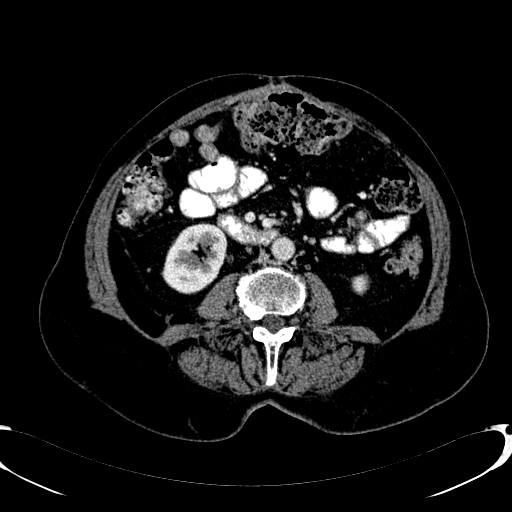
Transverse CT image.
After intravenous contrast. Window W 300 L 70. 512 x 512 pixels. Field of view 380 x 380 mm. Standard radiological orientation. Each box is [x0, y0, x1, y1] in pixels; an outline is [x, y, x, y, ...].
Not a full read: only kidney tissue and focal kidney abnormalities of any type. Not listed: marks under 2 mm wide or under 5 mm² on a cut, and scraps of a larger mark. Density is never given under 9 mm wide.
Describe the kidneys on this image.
The right renal parenchyma is at [163, 222, 228, 295]. Left kidney [350, 273, 371, 297], at the level of its lower pole.
No focal abnormality is marked in either kidney on this image.